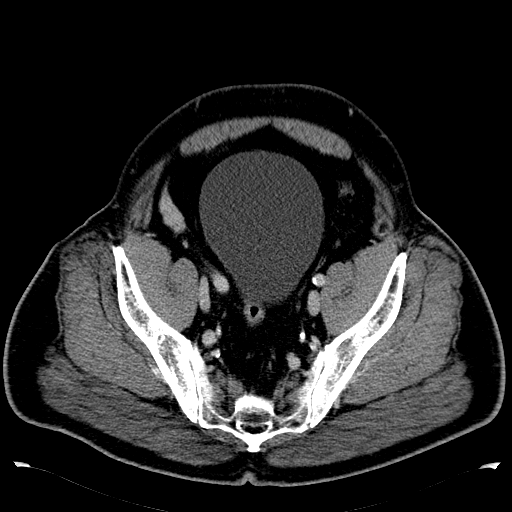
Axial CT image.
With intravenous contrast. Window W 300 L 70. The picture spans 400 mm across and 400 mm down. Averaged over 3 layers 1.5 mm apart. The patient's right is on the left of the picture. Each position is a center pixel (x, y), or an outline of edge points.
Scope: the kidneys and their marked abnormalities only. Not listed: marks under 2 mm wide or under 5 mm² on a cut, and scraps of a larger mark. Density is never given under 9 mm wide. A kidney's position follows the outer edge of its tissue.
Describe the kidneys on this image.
No kidney is on this slice, which lies about 12 cm below the level of the kidneys.